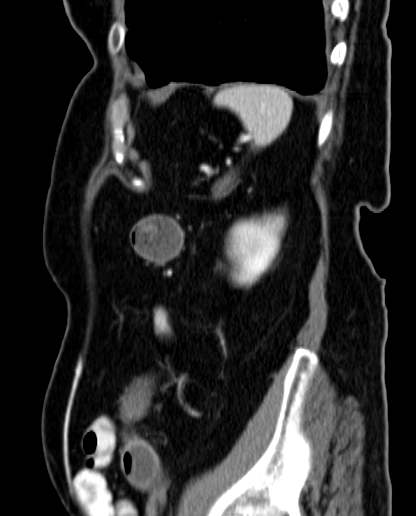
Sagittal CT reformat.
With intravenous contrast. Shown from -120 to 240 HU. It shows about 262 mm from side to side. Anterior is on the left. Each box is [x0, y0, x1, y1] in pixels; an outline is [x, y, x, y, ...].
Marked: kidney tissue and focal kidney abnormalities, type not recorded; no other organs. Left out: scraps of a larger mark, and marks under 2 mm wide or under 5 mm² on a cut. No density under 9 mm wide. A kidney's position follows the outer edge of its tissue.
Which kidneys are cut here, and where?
Left kidney tissue: outline [272, 217, 277, 217, 280, 220, 279, 235, 277, 239, 278, 244, 274, 255, 267, 267, 260, 274, 248, 282, 241, 282, 239, 276, 240, 265, 238, 263, 238, 256, 234, 250, 236, 228, 241, 224, 253, 224, 255, 226, 259, 226, 261, 224, 266, 223].
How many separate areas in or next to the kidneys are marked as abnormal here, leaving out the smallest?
None.
The left kidney shows no marked focal lesion here.